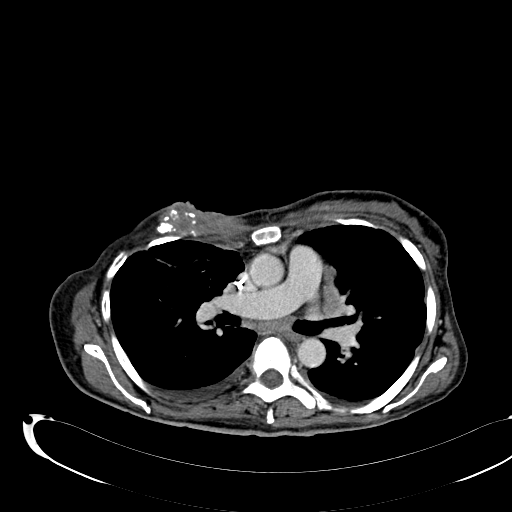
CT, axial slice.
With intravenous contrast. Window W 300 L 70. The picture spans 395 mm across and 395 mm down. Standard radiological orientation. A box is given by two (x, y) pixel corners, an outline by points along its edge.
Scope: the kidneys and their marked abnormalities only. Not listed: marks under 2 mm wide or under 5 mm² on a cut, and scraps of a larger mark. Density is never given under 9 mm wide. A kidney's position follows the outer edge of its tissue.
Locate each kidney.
The slice lies above the level of the kidneys, by roughly 12 cm; no kidney tissue is cut.
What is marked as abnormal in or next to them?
None.